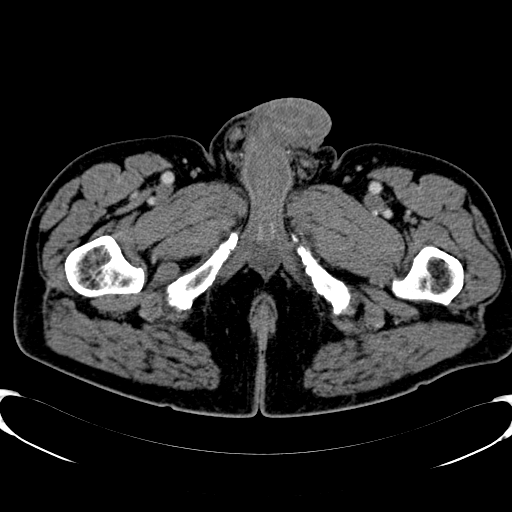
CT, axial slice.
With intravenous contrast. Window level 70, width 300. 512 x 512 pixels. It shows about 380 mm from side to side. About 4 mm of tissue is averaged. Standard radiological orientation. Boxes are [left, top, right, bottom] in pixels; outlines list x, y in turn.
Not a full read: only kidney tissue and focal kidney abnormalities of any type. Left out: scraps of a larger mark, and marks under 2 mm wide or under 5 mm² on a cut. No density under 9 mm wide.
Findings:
The slice lies below the level of the kidneys, by about 23 cm; no kidney tissue is cut.